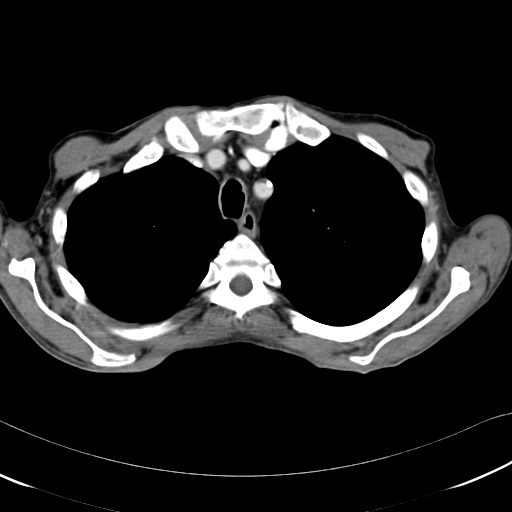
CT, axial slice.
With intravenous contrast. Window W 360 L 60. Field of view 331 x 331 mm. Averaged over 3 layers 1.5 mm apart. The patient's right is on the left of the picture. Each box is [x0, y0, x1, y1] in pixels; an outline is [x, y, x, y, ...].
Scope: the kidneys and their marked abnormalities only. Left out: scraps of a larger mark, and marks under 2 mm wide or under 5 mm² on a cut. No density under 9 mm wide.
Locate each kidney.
No kidney is on this slice, which lies roughly 19 cm above the level of the kidneys.
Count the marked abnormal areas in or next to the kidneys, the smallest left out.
None.